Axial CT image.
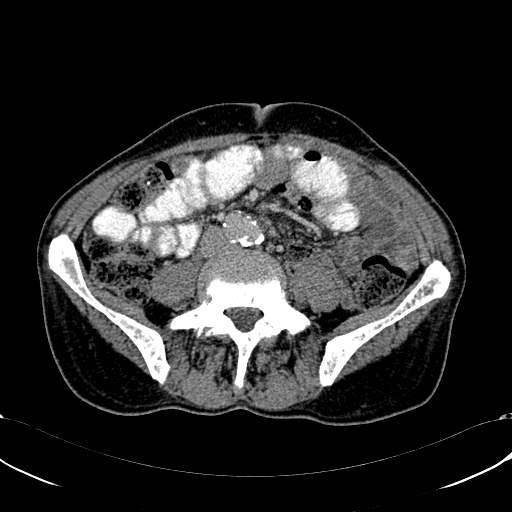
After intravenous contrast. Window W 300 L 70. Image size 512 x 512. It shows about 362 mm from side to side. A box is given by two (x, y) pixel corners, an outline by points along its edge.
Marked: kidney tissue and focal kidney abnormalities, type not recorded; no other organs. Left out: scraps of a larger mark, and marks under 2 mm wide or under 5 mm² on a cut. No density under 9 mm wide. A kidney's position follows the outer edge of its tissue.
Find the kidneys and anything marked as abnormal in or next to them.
This slice is less than 3 cm below the level of the kidneys and shows no kidney.